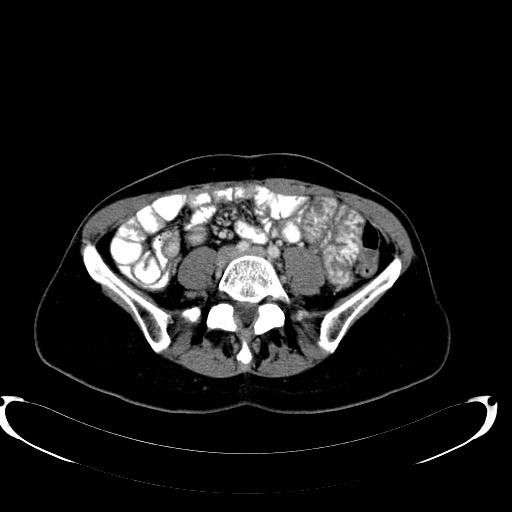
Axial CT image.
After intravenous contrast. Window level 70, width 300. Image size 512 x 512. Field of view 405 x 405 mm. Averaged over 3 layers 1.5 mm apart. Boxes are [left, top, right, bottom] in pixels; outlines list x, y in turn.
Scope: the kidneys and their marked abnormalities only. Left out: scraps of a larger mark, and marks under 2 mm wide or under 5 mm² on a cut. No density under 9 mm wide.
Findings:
No kidney is on this slice, which lies about 5 cm below the level of the kidney.